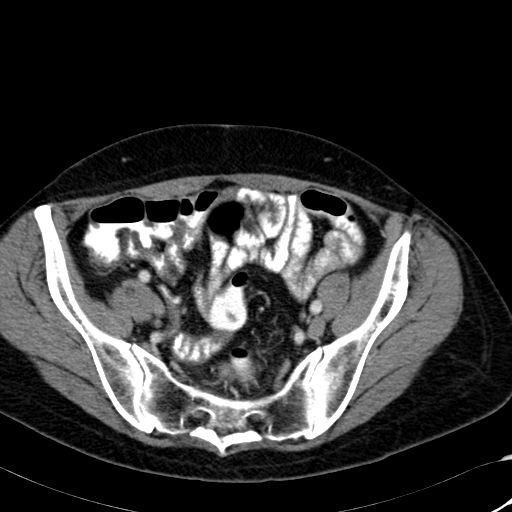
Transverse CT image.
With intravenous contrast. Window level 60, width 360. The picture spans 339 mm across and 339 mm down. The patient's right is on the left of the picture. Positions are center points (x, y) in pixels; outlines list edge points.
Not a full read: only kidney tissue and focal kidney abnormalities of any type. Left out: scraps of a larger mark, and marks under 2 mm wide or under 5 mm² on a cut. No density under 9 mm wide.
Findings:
The slice lies below the level of the kidney, by about 10 cm; no kidney tissue is cut.